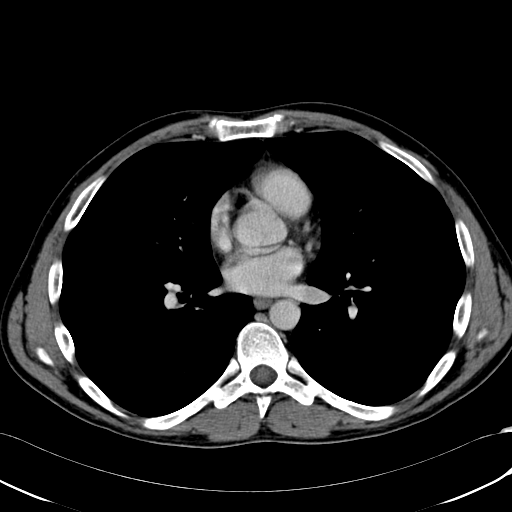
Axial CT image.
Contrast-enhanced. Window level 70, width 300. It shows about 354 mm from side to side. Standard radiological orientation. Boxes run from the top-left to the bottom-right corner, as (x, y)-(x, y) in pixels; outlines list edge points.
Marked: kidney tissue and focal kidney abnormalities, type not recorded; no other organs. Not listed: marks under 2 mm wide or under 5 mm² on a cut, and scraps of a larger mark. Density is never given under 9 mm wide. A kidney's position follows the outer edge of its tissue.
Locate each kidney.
The slice lies above the level of the kidneys, by roughly 13 cm; no kidney tissue is cut.
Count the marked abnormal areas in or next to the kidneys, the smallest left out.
None.